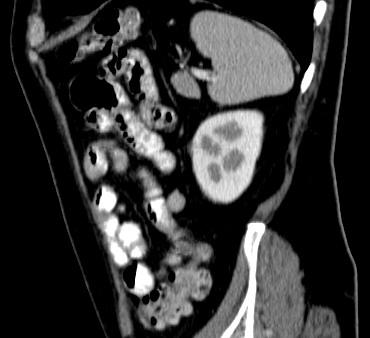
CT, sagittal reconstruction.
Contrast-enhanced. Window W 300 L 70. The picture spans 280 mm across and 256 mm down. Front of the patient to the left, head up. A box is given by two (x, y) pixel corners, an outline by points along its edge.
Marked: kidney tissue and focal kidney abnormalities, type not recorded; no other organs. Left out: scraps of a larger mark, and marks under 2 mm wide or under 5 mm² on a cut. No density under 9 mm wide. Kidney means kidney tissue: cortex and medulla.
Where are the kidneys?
Left kidney tissue: outline (228, 111) (258, 112) (263, 117) (263, 138) (259, 156) (256, 161) (255, 171) (250, 184) (237, 199) (227, 204) (222, 204) (210, 200) (202, 191) (195, 176) (193, 162) (191, 158) (192, 155) (189, 152) (189, 149) (192, 147) (193, 145) (191, 141) (197, 129) (203, 121) (209, 117) (225, 113).
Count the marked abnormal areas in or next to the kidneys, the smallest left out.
None to list on this cut.